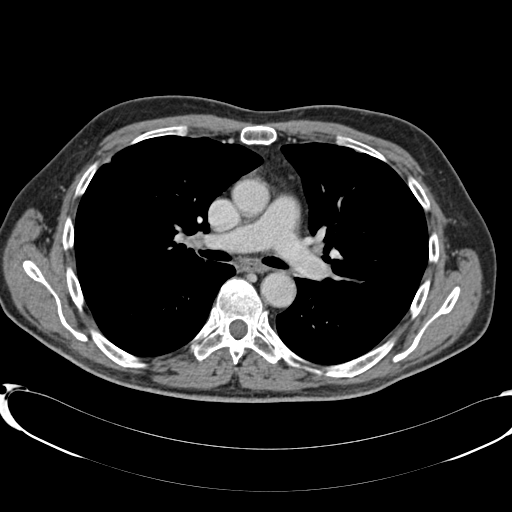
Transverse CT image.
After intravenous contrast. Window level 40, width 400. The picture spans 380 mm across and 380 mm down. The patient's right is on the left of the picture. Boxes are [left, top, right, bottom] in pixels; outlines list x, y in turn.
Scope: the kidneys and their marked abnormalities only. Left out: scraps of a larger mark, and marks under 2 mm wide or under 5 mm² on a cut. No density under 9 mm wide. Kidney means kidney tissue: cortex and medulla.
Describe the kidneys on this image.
The slice lies above the level of the kidney, by about 20 cm; no kidney tissue is cut.